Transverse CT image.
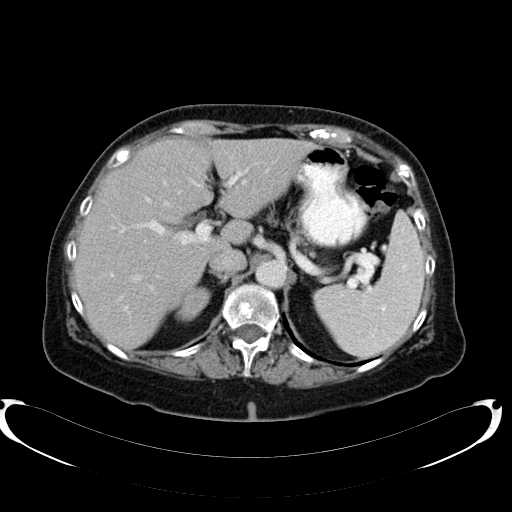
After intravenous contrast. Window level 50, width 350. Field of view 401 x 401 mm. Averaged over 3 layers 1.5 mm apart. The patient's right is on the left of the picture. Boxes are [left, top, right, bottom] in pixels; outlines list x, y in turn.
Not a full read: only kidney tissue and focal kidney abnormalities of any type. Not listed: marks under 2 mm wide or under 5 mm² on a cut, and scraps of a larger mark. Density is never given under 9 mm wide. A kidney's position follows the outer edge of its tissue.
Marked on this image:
Right kidney tissue: outline [198, 287, 206, 287, 209, 291, 208, 304, 204, 307, 202, 312, 200, 313, 198, 317, 196, 317, 192, 320, 177, 319, 176, 318, 176, 301, 186, 294, 188, 294, 190, 291, 197, 289], cut through its upper pole. The left kidney ends at about this level.
The right kidney shows no marked focal lesion here.